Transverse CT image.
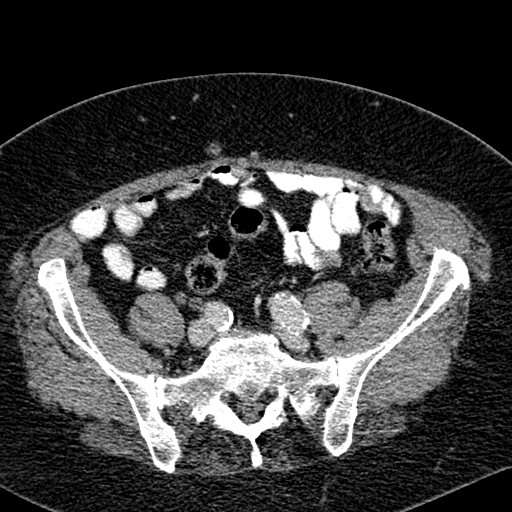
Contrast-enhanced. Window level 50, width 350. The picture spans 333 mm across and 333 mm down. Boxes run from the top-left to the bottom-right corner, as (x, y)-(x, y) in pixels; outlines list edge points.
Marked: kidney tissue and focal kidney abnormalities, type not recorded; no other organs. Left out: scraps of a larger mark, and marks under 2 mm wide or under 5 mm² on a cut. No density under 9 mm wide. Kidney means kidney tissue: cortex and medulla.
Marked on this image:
The slice lies below the level of the kidneys, by roughly 6 cm; no kidney tissue is cut.